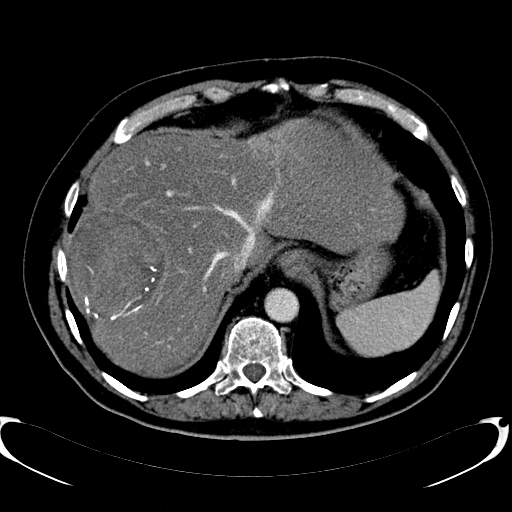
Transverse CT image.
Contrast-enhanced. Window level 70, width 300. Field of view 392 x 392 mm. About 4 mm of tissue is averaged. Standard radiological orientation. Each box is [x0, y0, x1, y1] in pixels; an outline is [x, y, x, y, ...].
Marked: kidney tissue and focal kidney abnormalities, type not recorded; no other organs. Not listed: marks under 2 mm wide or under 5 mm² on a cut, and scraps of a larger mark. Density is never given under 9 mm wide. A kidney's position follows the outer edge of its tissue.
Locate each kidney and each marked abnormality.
No kidney is on this slice, which lies roughly 4 cm above the level of the kidneys.